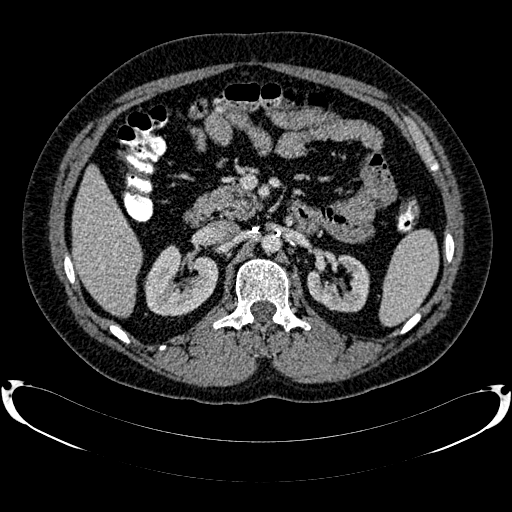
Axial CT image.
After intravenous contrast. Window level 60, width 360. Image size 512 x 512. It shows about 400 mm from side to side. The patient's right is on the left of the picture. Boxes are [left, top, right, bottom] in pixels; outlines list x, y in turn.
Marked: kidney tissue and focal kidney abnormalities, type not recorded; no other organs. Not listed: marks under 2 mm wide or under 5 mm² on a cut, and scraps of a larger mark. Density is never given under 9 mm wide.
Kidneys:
Right kidney [144, 244, 220, 318]. The left renal parenchyma is at [305, 254, 372, 314].
No focal abnormality is marked in either kidney on this image.